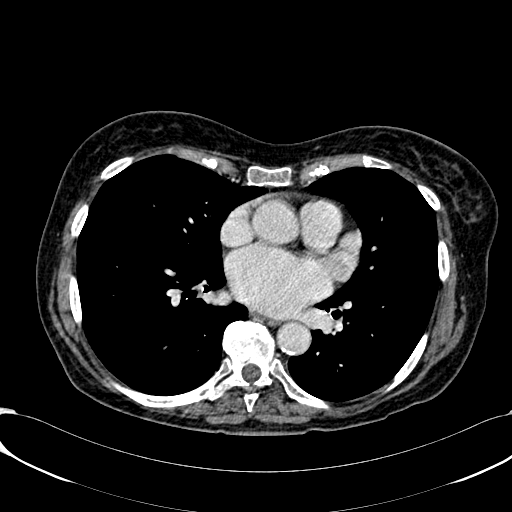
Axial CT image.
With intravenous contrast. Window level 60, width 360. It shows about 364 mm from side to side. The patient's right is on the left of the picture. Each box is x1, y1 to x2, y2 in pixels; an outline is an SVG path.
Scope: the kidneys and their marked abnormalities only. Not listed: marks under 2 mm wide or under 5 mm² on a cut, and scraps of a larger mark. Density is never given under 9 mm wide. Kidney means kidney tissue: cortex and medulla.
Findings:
The slice lies above the level of the kidneys, by about 14 cm; no kidney tissue is cut.